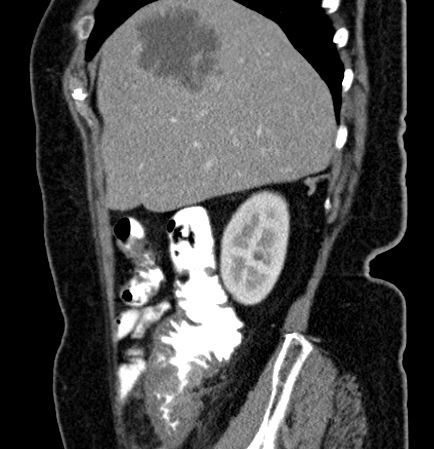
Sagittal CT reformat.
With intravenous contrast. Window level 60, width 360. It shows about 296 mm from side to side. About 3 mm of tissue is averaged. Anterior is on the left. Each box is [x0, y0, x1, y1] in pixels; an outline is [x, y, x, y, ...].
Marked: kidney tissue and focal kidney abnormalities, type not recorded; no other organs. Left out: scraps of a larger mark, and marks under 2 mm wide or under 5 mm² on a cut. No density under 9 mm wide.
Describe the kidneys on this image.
Right kidney [219, 191, 291, 307].
The right kidney has an abnormality of 6 x 4 mm, at [252, 253, 263, 262].